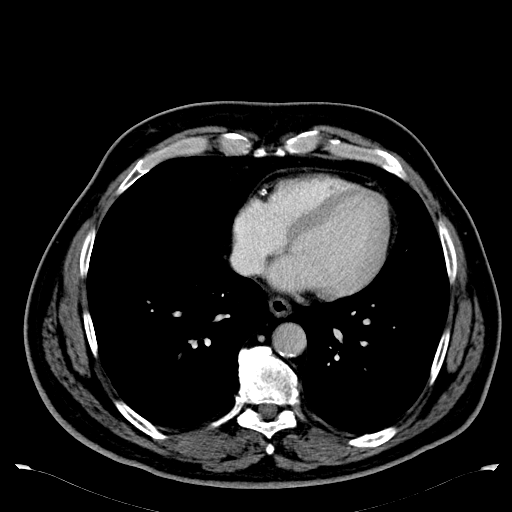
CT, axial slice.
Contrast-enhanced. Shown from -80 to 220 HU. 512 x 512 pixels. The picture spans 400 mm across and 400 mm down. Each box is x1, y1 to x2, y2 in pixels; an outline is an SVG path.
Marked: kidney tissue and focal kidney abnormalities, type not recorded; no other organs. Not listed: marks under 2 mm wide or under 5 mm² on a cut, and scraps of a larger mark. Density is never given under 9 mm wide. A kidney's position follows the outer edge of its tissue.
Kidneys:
This slice is roughly 8 cm above the level of the kidneys and shows no kidney.